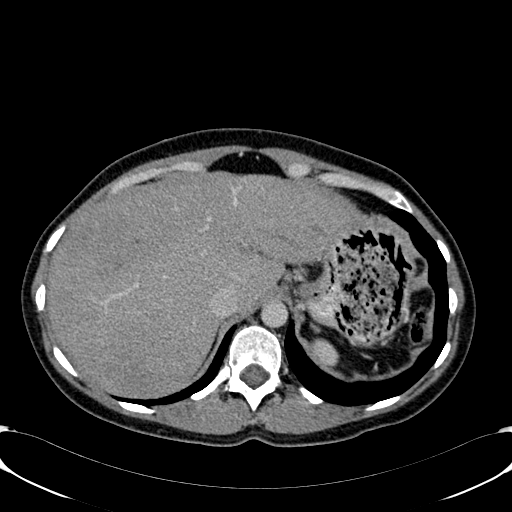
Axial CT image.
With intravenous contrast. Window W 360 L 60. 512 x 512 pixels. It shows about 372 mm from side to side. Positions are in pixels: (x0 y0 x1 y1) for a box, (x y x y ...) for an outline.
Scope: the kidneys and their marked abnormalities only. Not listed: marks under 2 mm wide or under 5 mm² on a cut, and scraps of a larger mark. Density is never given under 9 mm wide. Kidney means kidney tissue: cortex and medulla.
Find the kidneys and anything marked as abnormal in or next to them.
No right kidney on this image. Left kidney tissue: outline (316 340 325 340 328 341 331 344 338 354 338 363 337 364 332 366 327 366 318 362 314 358 312 352 312 345); the slice crosses its upper third.
No focal abnormality is recorded in the left kidney on this cut.